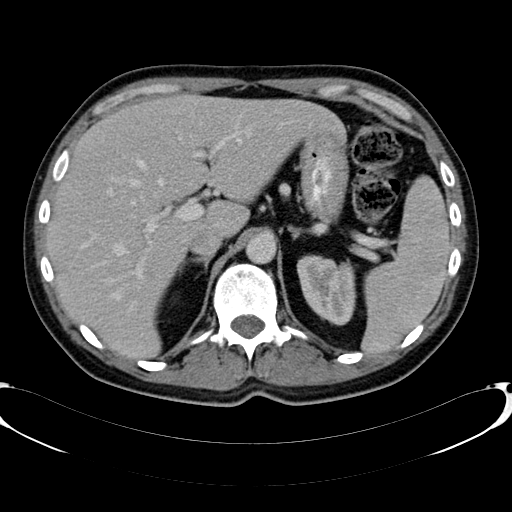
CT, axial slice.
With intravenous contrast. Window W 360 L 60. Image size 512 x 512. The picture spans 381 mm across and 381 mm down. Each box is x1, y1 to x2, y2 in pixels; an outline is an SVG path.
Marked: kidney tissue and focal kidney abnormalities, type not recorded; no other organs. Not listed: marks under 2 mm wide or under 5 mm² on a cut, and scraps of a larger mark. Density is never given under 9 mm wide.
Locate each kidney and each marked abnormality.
The right kidney ends at about this level. The left renal parenchyma is at x1=295 y1=253 x2=358 y2=327; the slice crosses its upper pole.
No lesion is recorded in the left kidney on this cut.